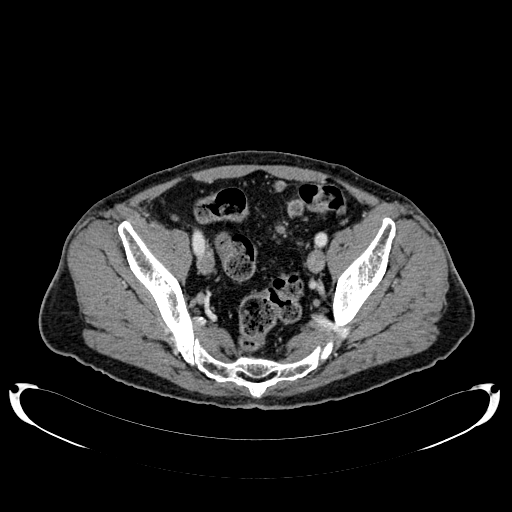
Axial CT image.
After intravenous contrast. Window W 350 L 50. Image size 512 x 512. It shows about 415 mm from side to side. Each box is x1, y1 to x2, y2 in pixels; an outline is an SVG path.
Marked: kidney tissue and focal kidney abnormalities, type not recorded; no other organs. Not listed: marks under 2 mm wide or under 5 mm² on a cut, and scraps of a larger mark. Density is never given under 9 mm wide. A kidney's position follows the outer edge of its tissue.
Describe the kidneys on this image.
This slice is roughly 12 cm below the level of the kidneys and shows no kidney.